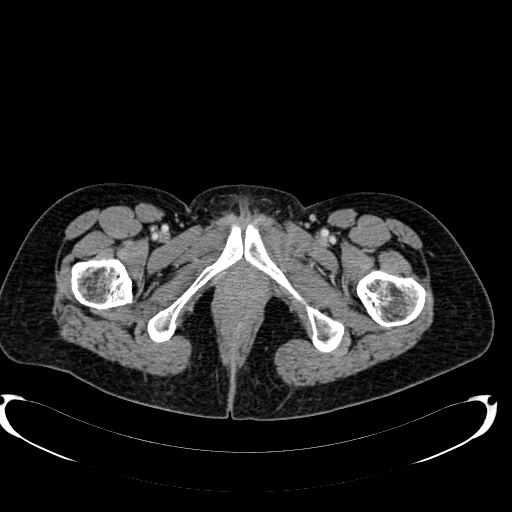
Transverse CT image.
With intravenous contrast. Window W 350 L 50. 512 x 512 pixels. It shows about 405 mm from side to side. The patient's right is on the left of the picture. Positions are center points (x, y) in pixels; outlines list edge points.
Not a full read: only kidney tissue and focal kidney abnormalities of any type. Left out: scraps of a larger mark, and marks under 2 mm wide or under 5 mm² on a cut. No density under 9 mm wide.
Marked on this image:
No kidney is on this slice, which lies roughly 22 cm below the level of the kidney.